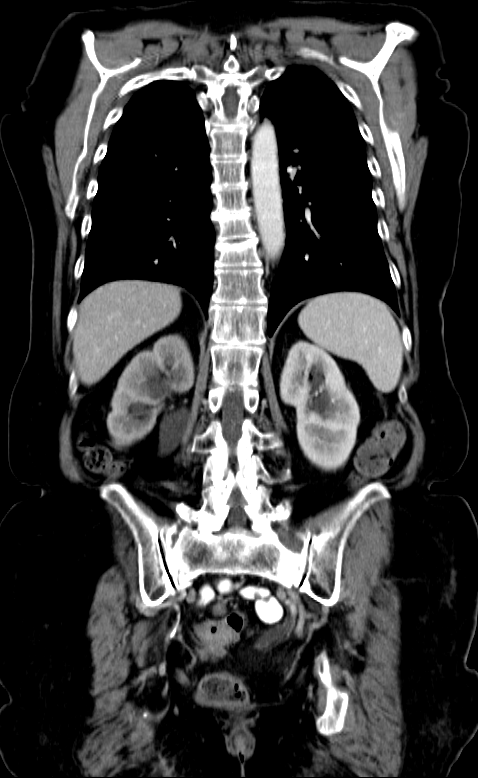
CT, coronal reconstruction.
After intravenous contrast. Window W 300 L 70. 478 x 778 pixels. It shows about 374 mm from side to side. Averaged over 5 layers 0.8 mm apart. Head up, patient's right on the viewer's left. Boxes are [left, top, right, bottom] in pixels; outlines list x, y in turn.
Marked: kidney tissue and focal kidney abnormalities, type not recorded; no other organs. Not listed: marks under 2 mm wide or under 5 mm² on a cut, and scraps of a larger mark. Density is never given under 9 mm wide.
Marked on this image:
The right renal parenchyma is at [105, 333, 196, 448]. The left renal parenchyma is at [278, 339, 362, 472].
No focal abnormality is marked in either kidney on this image.